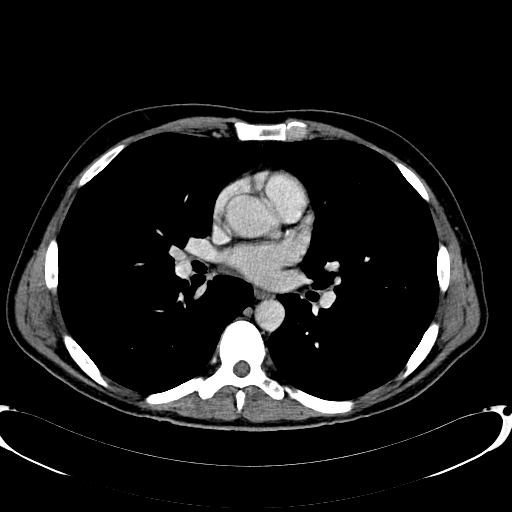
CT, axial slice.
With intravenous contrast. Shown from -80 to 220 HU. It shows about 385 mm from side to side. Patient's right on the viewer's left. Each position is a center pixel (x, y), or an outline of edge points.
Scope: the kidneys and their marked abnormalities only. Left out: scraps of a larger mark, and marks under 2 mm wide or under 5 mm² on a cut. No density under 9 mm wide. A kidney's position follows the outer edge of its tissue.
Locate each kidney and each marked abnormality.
The slice lies above the level of the kidneys, by about 15 cm; no kidney tissue is cut.